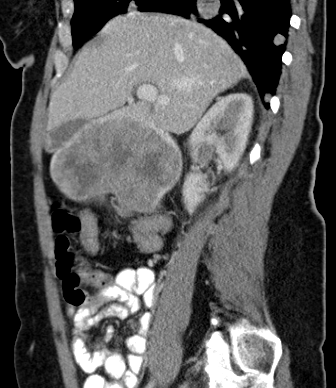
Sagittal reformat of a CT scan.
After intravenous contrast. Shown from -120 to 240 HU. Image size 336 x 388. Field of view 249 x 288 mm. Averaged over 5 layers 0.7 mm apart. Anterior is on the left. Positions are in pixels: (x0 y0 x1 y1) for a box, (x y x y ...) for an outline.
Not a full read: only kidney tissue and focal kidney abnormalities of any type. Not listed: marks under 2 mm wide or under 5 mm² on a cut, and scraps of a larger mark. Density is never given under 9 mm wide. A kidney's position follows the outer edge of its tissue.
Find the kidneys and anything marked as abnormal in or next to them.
Right kidney tissue: outline (234 92 245 93 252 99 253 115 249 141 238 161 229 173 224 175 217 170 214 170 212 172 208 181 207 193 198 207 195 210 190 210 183 201 183 186 189 173 189 167 187 162 190 137 201 119 217 100).
No focal abnormality is marked in the right kidney on this image.